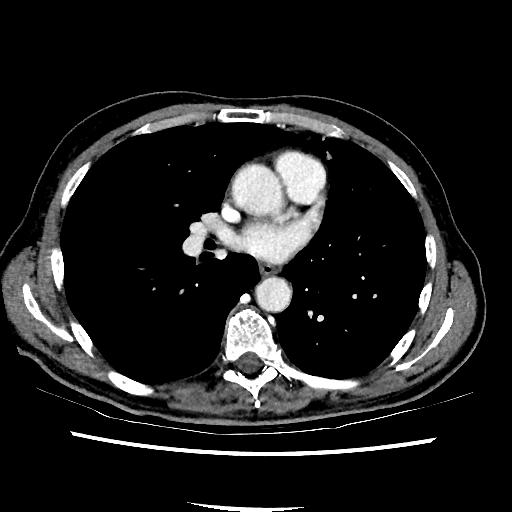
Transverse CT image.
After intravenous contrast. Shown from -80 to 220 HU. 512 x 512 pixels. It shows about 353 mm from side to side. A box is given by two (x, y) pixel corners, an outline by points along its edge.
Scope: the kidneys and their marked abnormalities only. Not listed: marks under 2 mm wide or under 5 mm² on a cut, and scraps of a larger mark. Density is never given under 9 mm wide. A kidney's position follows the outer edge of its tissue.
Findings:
The slice lies above the level of the kidneys, by about 11 cm; no kidney tissue is cut.